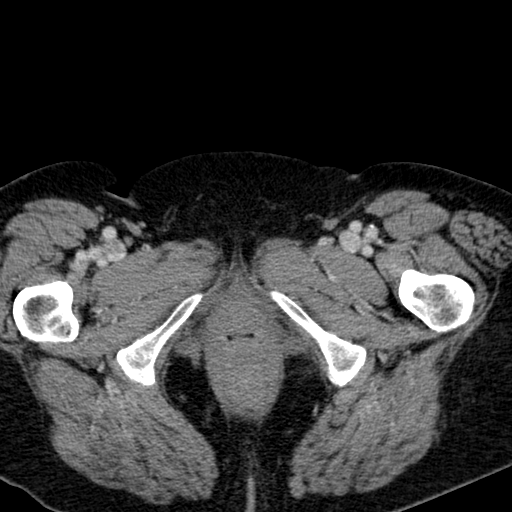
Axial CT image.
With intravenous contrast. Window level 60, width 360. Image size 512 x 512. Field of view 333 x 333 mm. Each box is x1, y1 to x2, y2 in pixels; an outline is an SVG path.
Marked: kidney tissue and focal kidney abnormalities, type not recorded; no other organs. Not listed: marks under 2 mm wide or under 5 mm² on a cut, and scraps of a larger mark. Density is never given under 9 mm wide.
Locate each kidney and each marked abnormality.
This slice is about 21 cm below the level of the kidneys and shows no kidney.